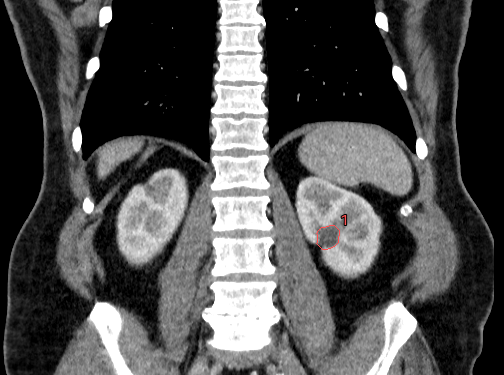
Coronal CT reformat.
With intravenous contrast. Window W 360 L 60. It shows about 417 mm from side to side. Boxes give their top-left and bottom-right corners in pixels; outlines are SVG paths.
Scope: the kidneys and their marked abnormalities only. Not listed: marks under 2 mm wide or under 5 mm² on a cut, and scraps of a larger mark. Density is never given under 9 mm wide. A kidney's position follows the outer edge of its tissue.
Right kidney tissue: x1=116 y1=167 x2=189 y2=264. Left kidney tissue: outline M309 176L324 179L362 196L372 206L374 211L382 220L380 250L372 266L367 272L356 277H345L337 273L327 265L323 257L322 249L336 243L338 232L334 227L322 229L319 232L320 238L319 243L317 245L308 239L297 213V192L301 181Z.
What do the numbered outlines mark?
1. Abnormality of the left kidney, medial mid portion, 20 by 17 mm, about 20 HU inside, near water density.